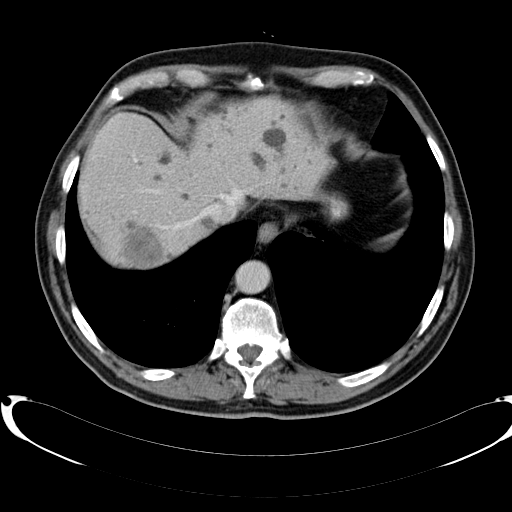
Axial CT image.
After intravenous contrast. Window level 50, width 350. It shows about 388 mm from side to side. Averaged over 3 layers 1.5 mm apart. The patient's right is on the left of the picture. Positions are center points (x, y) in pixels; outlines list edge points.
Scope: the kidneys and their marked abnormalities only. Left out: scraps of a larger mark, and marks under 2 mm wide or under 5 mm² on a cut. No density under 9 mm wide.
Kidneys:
The slice lies above the level of the kidneys, by about 7 cm; no kidney tissue is cut.